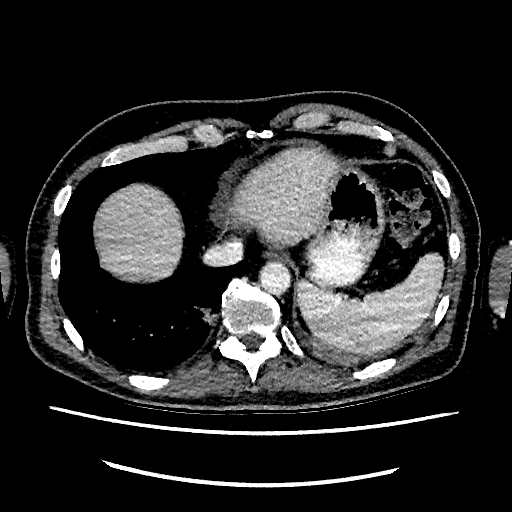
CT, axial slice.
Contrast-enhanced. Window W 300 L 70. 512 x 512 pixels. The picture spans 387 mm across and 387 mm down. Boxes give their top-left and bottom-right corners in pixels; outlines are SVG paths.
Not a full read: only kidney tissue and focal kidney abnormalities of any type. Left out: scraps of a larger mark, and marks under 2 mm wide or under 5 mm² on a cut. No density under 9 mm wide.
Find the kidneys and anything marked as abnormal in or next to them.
This slice is roughly 5 cm above the level of the kidney and shows no kidney.